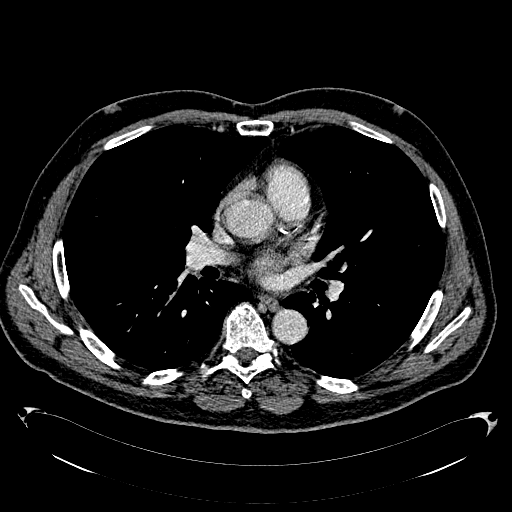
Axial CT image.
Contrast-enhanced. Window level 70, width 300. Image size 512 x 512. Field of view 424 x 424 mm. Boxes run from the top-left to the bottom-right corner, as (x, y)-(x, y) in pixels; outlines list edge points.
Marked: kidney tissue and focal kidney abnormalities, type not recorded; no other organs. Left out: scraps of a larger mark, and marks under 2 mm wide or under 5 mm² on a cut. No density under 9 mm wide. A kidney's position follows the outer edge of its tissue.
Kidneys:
No kidney is on this slice, which lies about 14 cm above the level of the kidney.